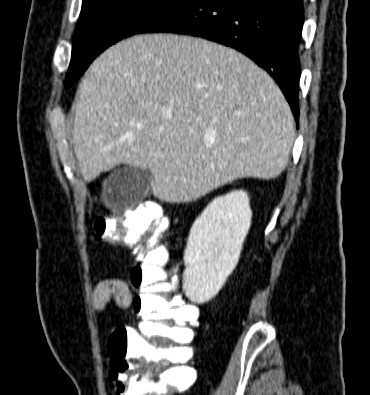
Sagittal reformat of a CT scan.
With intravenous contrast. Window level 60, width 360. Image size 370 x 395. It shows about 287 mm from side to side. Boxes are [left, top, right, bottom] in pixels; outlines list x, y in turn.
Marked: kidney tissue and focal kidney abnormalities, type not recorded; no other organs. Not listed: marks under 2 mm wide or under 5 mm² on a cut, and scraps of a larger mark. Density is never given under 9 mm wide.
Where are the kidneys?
Right kidney tissue: outline [227, 193, 247, 193, 248, 200, 250, 202, 251, 221, 246, 234, 246, 239, 241, 245, 237, 263, 234, 266, 233, 270, 227, 274, 219, 290, 207, 302, 195, 302, 186, 295, 184, 288, 184, 277, 186, 270, 184, 257, 185, 248, 191, 230, 199, 215, 209, 206, 210, 203, 216, 197, 220, 197].
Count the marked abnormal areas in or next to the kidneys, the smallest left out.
None.
No focal abnormality is marked in the right kidney on this image.